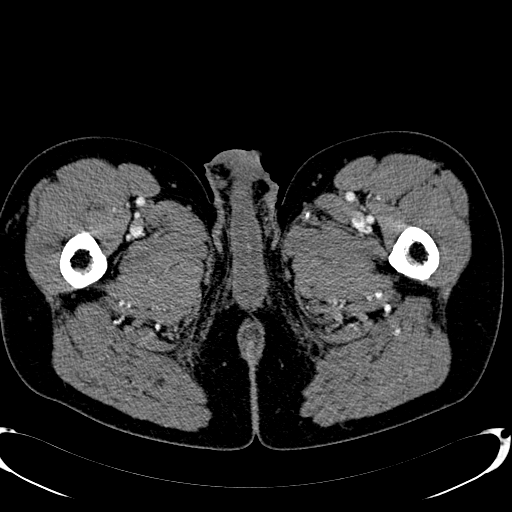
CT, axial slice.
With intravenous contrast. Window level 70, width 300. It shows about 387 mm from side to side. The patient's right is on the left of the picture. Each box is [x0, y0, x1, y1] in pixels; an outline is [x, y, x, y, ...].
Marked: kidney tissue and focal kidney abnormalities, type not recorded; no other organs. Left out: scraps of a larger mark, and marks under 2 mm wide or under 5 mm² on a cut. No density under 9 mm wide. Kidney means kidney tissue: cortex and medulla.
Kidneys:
No kidney is on this slice, which lies roughly 30 cm below the level of the kidney.